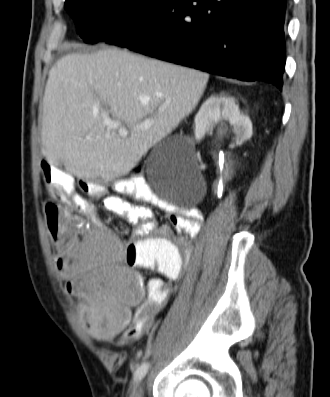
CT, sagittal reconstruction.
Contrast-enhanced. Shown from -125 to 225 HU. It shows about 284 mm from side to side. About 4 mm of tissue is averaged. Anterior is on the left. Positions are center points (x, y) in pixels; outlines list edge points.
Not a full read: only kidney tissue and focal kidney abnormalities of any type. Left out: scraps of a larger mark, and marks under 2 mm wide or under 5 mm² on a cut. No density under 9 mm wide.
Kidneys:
Right kidney tissue: outline (212, 93) (228, 93) (234, 96) (238, 100) (240, 111) (251, 120) (252, 135) (243, 144) (236, 146) (235, 135) (232, 127) (229, 121) (224, 116) (221, 117) (217, 125) (209, 134) (206, 134) (199, 139) (192, 139) (196, 112).
Focal abnormality of the right kidney, 66 x 54 mm, outline (174, 135) (190, 136) (193, 140) (196, 141) (194, 146) (195, 153) (198, 163) (200, 167) (203, 169) (202, 172) (205, 178) (206, 189) (203, 200) (194, 209) (177, 208) (162, 200) (159, 200) (150, 187) (148, 178) (145, 173) (144, 166) (149, 154) (156, 144) (156, 141) (160, 141) (167, 136); average density 15 HU, close to water in density.
Focal abnormality of the right kidney, posterior part, at center (245, 111).